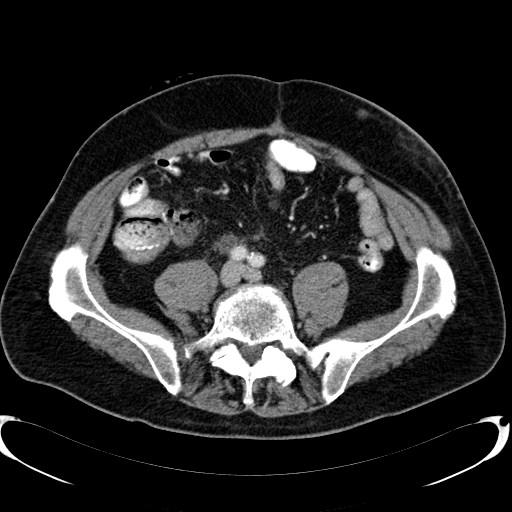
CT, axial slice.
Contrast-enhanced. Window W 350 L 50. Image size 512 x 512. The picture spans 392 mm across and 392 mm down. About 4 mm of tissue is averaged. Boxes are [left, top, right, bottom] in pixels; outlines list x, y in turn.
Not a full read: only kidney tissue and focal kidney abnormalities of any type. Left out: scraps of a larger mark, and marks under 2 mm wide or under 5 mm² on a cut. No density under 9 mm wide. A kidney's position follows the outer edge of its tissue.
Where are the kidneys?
This slice is about 3 cm below the level of the kidneys and shows no kidney.
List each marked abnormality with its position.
None.